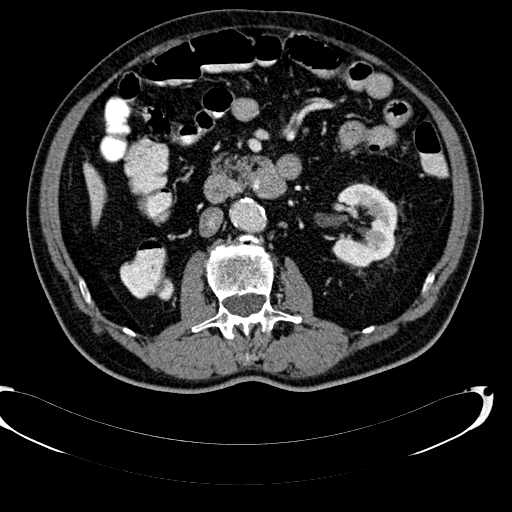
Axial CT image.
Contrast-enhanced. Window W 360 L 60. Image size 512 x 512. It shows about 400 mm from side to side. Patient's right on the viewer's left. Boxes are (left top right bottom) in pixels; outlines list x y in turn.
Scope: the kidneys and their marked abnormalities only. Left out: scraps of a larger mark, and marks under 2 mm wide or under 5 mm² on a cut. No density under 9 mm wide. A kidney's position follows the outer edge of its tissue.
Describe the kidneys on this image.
The right renal fossa holds no kidney. Left kidney tissue: outline (352 184 369 184 372 187 378 188 396 206 397 223 396 228 394 229 395 243 393 250 385 259 373 261 371 264 367 266 355 266 348 264 347 262 340 260 333 251 335 242 340 237 352 238 354 241 357 242 363 241 364 233 371 227 372 220 374 219 369 214 369 211 365 207 361 205 351 205 339 202 339 193 343 189 351 186), at the level of its middle third.